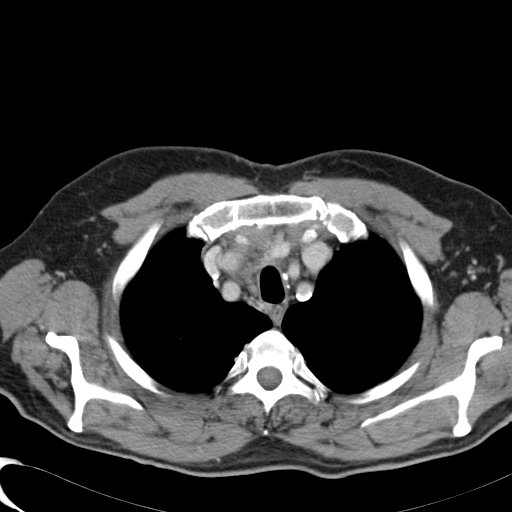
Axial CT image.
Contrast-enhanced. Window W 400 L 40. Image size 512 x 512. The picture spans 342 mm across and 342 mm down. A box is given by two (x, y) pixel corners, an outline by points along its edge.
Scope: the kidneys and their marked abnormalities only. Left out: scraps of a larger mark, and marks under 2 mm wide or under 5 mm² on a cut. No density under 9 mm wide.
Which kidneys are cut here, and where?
This slice is about 24 cm above the level of the kidneys and shows no kidney.
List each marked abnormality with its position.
None.